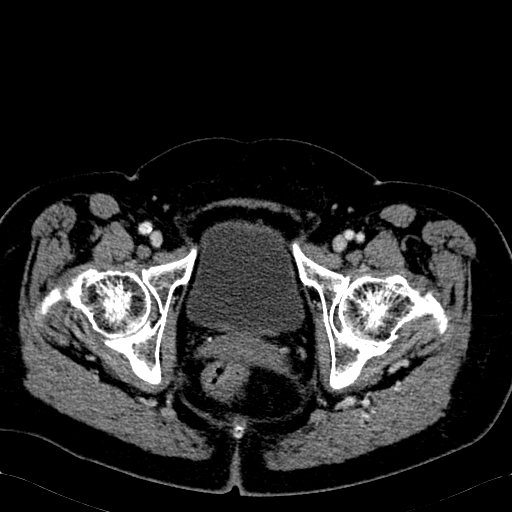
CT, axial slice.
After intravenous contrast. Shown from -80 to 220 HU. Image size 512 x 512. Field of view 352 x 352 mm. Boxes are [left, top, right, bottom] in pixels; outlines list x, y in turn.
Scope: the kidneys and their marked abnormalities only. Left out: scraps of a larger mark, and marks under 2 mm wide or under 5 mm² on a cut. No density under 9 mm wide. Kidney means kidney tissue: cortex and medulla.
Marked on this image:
The slice lies below the level of the kidney, by about 17 cm; no kidney tissue is cut.